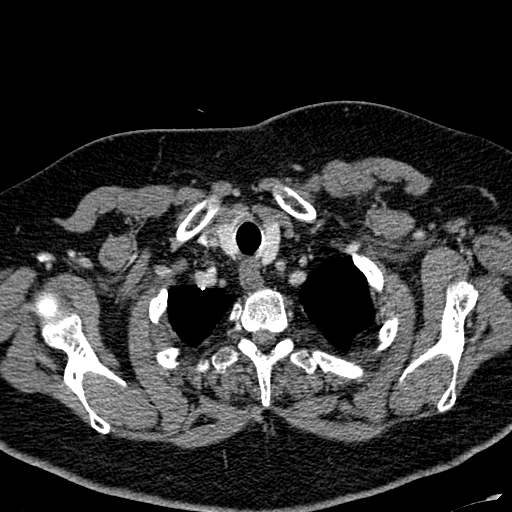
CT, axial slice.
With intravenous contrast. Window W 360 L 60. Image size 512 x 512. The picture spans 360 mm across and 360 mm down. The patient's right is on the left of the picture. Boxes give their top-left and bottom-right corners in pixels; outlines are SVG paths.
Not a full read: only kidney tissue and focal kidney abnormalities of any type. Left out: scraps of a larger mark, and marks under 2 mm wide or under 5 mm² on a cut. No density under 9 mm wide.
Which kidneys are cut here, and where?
The slice lies above the level of the kidneys, by about 25 cm; no kidney tissue is cut.
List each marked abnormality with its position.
None.